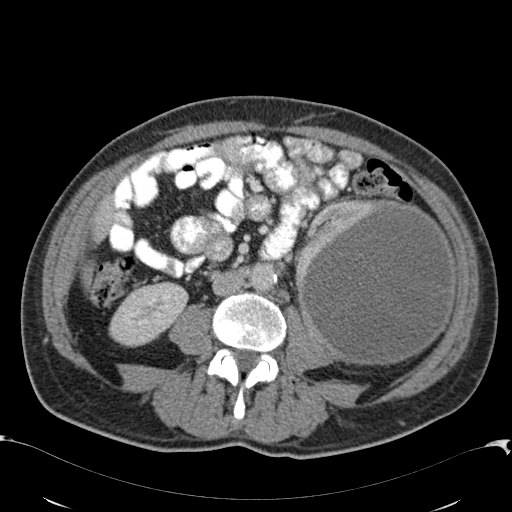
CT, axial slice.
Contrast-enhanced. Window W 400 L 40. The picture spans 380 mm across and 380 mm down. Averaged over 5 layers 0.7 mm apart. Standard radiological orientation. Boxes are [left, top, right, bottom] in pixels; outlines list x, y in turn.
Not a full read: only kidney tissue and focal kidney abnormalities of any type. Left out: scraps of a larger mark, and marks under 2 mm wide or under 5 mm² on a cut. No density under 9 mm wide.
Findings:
The right renal parenchyma is at [107, 281, 190, 347], cut through its lower pole. Left kidney tissue: outline [367, 199, 382, 200, 370, 213, 362, 216, 345, 227, 335, 237, 327, 240, 308, 262, 304, 276, 304, 302, 309, 315, 310, 323, 317, 334, 325, 342, 329, 344, 338, 355, 349, 362, 347, 363, 327, 356, 317, 347, 313, 341, 302, 316, 296, 293, 295, 275, 300, 261, 301, 251, 305, 237, 316, 217, 324, 209, 330, 206].
The left kidney has a focal lesion of 12.5 x 11.4 cm, outline [385, 199, 401, 202, 411, 207, 415, 207, 424, 211, 441, 227, 446, 236, 446, 240, 451, 248, 451, 256, 454, 263, 455, 296, 453, 311, 451, 311, 444, 329, 436, 342, 427, 350, 414, 357, 389, 365, 353, 364, 337, 355, 330, 346, 317, 335, 311, 326, 304, 303, 305, 268, 310, 258, 326, 240, 334, 237, 344, 227, 361, 216, 369, 213, 379, 202]; about 15 HU inside, near water density, darker than the nearby kidney tissue (about 80 HU).
The right kidney shows no marked focal lesion here.